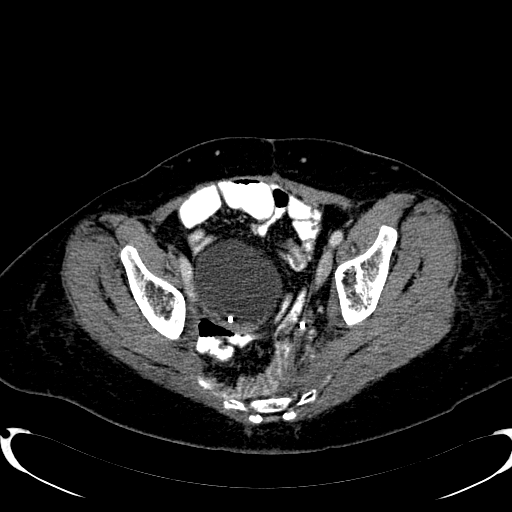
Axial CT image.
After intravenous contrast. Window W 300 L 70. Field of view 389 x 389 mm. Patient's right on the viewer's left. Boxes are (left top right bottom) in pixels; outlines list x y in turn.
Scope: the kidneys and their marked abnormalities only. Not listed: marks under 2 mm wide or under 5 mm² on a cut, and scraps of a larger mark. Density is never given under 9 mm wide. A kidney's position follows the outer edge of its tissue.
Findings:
No kidney is on this slice, which lies about 14 cm below the level of the kidneys.